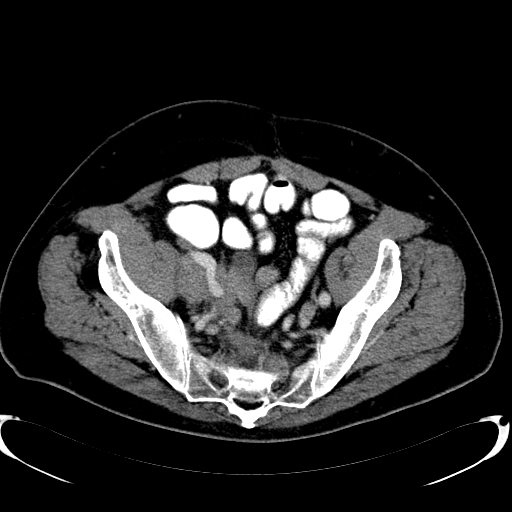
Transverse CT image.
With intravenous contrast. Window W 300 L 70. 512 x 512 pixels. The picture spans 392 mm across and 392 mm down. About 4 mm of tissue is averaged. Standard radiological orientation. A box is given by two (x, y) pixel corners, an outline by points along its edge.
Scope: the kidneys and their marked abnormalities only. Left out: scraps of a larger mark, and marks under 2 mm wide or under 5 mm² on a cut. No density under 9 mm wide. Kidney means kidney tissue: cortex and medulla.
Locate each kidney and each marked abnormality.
No kidney is on this slice, which lies about 9 cm below the level of the kidneys.